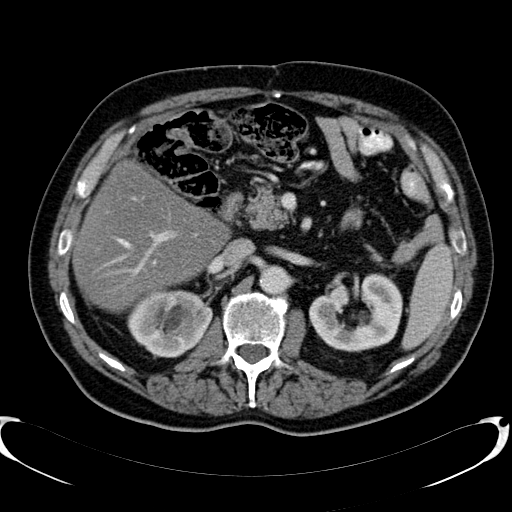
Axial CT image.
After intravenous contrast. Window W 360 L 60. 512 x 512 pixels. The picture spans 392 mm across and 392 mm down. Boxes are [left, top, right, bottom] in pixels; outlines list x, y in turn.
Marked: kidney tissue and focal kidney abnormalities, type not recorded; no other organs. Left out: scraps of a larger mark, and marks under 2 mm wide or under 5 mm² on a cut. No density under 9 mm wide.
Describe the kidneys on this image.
Right kidney tissue: [126, 289, 214, 360], cut through its upper third. The left renal parenchyma is at [307, 272, 404, 353].
No focal abnormality is recorded in either kidney on this cut.